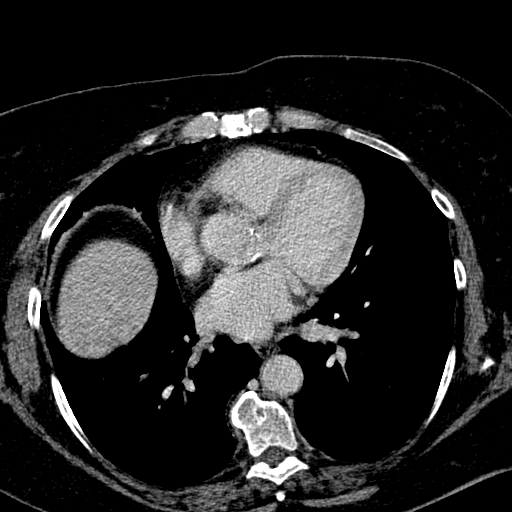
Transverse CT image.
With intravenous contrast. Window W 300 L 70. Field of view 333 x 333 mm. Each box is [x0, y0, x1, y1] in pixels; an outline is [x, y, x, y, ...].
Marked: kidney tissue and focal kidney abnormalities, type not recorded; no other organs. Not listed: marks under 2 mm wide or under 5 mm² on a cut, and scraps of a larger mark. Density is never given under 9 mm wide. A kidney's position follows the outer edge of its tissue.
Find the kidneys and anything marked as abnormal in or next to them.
The slice lies above the level of the kidneys, by about 11 cm; no kidney tissue is cut.